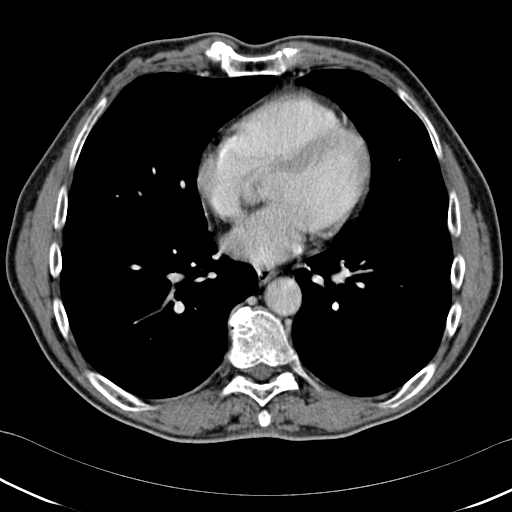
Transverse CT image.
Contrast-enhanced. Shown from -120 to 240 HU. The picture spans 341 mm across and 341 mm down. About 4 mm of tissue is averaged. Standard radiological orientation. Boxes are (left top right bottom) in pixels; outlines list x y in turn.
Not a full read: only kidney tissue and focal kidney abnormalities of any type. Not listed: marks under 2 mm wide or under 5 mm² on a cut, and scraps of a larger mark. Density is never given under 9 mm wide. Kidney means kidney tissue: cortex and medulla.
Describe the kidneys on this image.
The slice lies above the level of the kidneys, by about 8 cm; no kidney tissue is cut.